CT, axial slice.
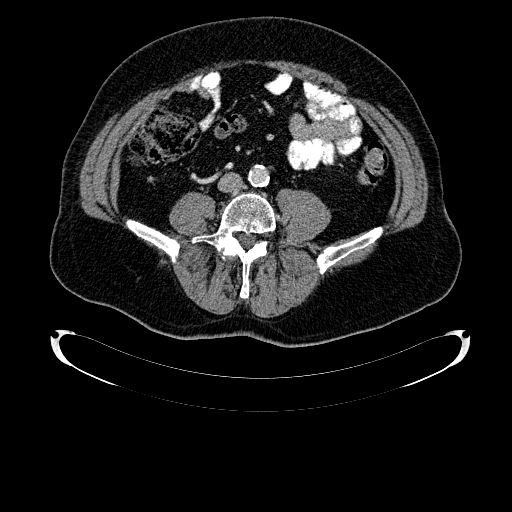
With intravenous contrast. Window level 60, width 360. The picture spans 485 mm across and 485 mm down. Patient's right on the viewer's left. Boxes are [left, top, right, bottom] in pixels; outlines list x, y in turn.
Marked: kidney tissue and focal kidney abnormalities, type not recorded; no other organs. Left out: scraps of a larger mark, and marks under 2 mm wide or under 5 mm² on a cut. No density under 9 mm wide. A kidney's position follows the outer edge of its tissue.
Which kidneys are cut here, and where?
This slice is less than 3 cm below the level of the kidneys and shows no kidney.
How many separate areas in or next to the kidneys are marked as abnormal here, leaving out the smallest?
None.